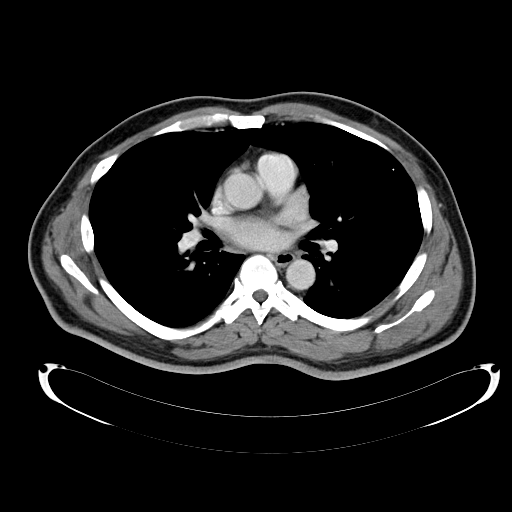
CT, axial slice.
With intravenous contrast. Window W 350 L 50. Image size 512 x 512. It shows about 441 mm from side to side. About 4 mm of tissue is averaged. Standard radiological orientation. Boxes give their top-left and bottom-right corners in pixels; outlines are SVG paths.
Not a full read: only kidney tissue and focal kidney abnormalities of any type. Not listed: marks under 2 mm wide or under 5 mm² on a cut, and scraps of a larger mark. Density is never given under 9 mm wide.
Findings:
The slice lies above the level of the kidneys, by roughly 12 cm; no kidney tissue is cut.